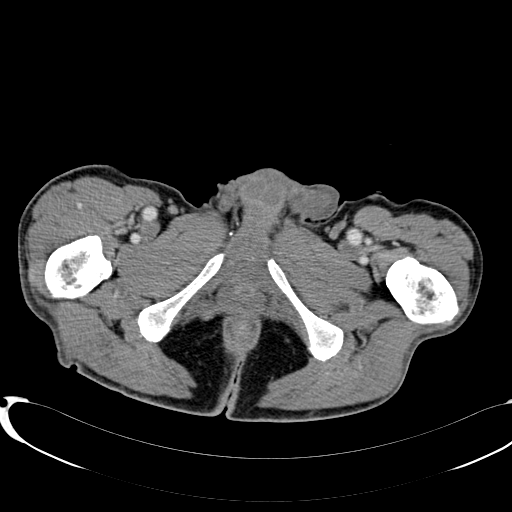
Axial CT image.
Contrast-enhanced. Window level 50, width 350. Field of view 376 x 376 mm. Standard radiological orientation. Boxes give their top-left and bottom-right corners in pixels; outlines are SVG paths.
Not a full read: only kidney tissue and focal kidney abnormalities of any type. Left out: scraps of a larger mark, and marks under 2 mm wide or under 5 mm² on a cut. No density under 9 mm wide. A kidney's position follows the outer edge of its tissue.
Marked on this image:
No kidney is on this slice, which lies about 24 cm below the level of the kidneys.